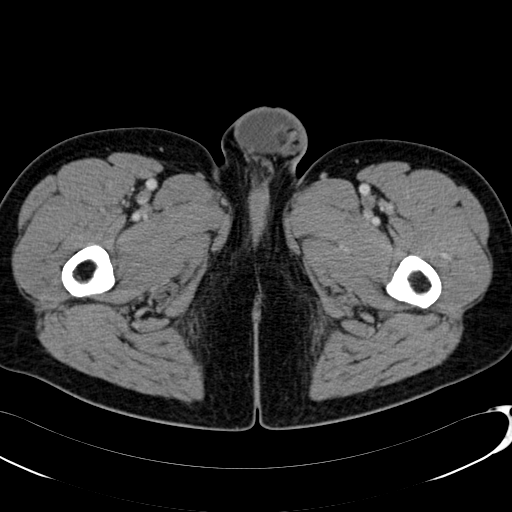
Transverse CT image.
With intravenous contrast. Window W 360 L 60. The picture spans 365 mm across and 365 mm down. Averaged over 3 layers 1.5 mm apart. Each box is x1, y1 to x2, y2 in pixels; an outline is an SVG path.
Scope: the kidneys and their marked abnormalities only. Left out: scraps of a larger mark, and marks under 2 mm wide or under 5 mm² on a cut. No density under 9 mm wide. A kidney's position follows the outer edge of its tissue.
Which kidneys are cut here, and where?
This slice is about 28 cm below the level of the kidneys and shows no kidney.
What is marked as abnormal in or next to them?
None.